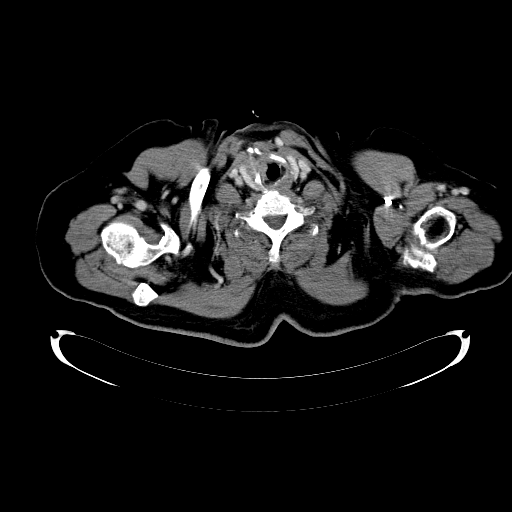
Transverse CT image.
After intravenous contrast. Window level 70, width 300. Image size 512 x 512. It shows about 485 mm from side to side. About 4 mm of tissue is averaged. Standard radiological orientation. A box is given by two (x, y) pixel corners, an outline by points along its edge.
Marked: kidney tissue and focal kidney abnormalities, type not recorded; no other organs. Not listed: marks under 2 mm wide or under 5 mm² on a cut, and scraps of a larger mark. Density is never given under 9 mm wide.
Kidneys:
This slice is about 28 cm above the level of the kidneys and shows no kidney.